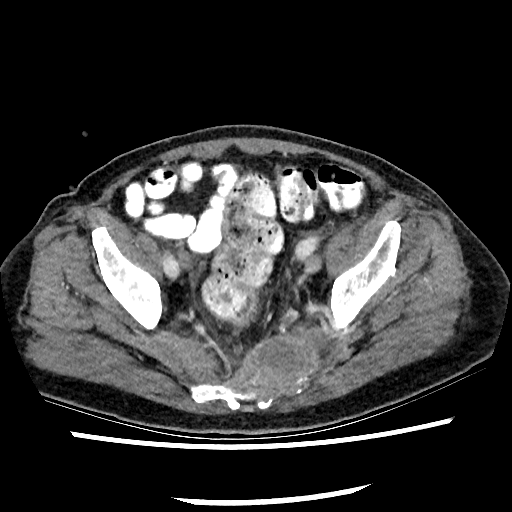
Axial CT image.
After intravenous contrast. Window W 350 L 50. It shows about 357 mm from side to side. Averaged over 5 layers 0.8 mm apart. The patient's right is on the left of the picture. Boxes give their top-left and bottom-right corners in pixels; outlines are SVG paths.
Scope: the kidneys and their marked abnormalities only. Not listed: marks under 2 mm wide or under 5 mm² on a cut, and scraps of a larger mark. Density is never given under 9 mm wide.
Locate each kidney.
This slice is about 7 cm below the level of the kidneys and shows no kidney.
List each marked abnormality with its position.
None.